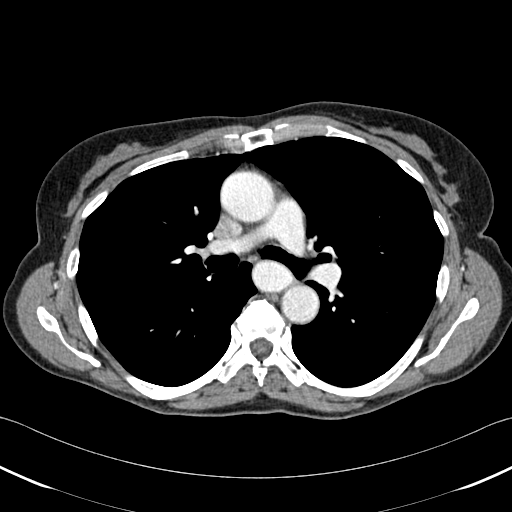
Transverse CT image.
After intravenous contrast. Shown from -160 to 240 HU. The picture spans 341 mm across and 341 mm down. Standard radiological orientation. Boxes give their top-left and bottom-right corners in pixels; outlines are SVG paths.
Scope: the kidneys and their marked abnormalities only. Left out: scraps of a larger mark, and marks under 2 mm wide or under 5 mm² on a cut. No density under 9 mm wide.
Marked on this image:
This slice is roughly 12 cm above the level of the kidneys and shows no kidney.